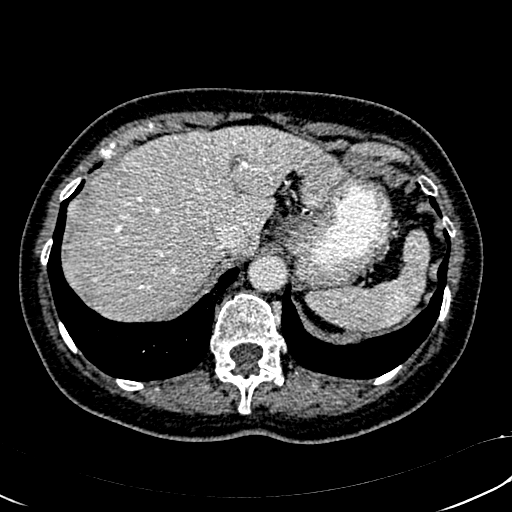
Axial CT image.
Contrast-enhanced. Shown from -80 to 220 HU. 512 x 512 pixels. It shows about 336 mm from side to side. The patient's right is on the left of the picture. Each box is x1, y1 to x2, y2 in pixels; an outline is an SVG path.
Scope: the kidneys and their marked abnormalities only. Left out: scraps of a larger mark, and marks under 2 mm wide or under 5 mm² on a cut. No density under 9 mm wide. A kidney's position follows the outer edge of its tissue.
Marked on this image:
This slice is less than 3 cm above the level of the kidneys and shows no kidney.